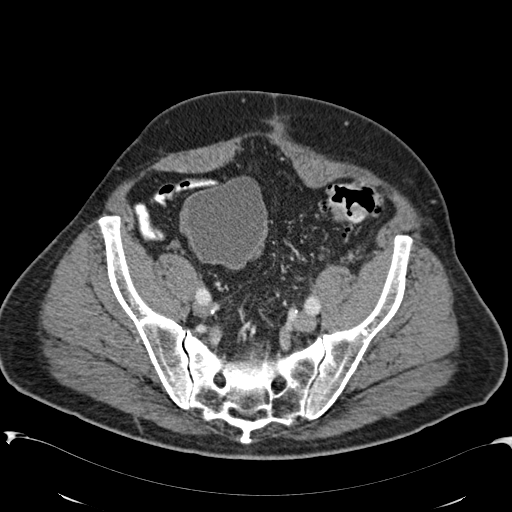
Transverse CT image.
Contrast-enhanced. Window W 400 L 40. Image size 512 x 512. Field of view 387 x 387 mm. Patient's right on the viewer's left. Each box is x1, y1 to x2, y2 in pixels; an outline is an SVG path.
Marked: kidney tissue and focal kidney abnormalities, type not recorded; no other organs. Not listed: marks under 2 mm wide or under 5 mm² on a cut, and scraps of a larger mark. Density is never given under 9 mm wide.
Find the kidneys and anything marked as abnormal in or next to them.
The slice lies below the level of the kidneys, by about 11 cm; no kidney tissue is cut.